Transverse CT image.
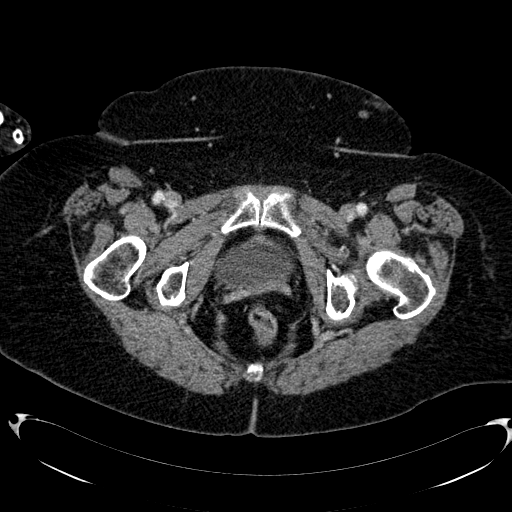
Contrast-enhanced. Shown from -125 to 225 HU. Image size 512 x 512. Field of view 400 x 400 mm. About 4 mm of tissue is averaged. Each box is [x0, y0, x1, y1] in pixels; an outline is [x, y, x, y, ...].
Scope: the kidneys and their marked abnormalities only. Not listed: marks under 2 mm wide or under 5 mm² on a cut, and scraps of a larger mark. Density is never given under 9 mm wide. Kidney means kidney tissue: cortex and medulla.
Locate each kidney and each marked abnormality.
No kidney is on this slice, which lies about 15 cm below the level of the kidneys.